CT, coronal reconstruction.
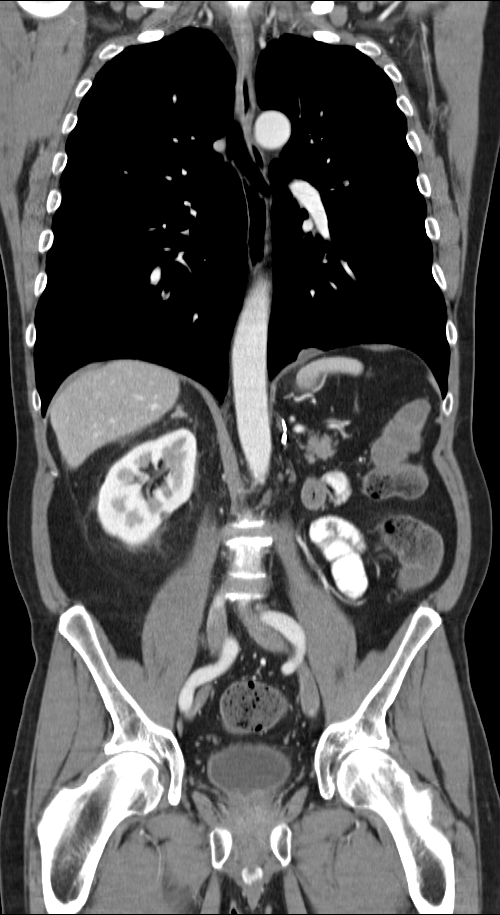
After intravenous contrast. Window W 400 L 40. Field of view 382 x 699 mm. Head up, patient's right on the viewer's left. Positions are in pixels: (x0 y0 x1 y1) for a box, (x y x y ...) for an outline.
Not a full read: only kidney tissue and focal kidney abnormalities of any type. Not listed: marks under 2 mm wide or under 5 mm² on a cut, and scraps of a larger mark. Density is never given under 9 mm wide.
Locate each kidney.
Right kidney tissue: outline (179 428 187 428 190 430 194 434 196 439 196 448 198 454 196 459 195 477 191 494 188 500 178 509 176 509 173 513 163 511 160 514 161 524 145 544 135 547 129 546 116 536 107 532 103 527 98 515 97 505 99 492 112 466 135 446 138 446 144 442 155 440 165 434 168 434 172 430 176 430). The left renal fossa holds no kidney.
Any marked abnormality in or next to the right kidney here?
Yes. 8 mm focal abnormality of the right kidney, medial part, at (158 510 170 522).
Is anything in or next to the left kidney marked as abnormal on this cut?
No.